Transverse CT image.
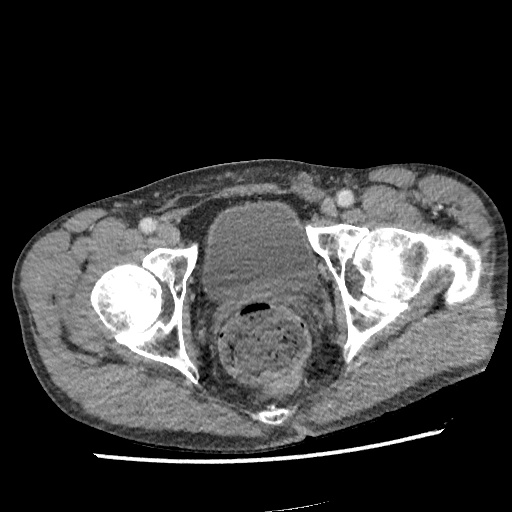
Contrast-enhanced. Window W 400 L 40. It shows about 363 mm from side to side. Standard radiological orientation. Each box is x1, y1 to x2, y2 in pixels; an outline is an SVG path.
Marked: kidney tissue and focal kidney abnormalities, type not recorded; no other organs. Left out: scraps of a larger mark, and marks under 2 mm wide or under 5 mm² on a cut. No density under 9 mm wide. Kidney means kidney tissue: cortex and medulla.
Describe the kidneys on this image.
This slice is about 15 cm below the level of the kidneys and shows no kidney.